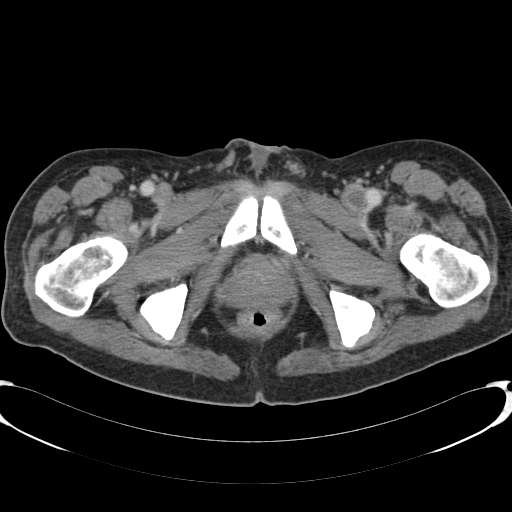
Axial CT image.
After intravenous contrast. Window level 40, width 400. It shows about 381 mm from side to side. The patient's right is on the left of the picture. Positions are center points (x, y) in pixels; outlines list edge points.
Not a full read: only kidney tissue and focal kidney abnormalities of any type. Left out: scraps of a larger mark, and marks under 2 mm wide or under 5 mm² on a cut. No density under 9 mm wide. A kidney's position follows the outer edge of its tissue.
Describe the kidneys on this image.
No kidney is on this slice, which lies roughly 23 cm below the level of the kidneys.